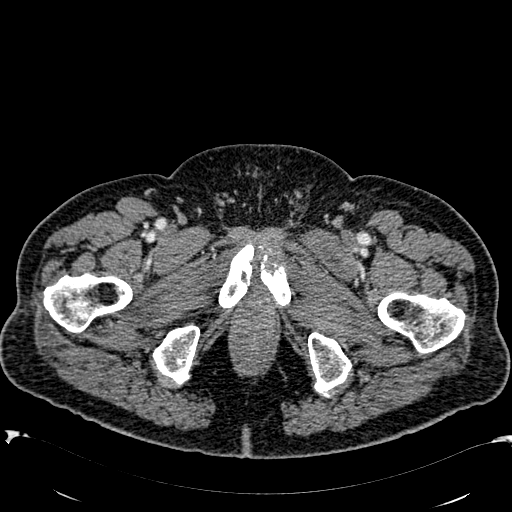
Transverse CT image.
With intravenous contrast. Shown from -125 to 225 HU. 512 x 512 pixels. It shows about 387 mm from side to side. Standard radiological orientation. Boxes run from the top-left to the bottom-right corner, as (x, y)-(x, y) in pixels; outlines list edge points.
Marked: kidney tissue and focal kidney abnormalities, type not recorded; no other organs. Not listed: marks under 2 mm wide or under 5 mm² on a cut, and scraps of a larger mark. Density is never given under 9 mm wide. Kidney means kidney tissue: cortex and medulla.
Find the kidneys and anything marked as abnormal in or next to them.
No kidney is on this slice, which lies about 22 cm below the level of the kidneys.